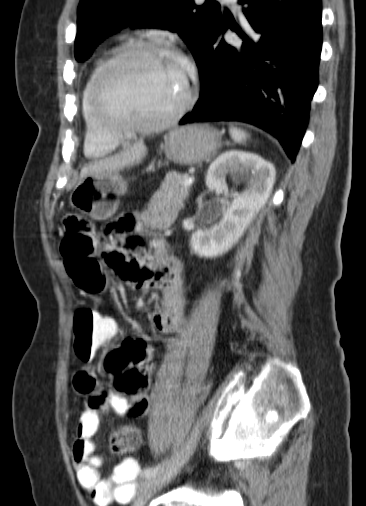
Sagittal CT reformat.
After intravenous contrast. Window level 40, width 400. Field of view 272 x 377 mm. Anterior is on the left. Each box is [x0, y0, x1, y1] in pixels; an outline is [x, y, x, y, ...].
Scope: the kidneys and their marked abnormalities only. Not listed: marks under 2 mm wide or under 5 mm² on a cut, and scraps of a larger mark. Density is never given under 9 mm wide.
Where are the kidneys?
Left kidney [189, 147, 277, 259].
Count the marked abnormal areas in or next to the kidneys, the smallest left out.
None.
No focal abnormality is marked in the left kidney on this image.